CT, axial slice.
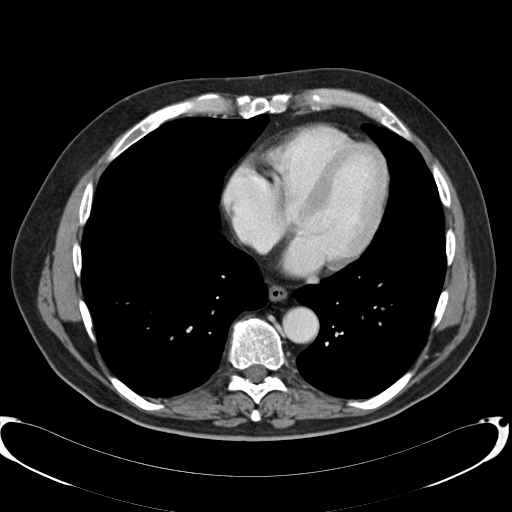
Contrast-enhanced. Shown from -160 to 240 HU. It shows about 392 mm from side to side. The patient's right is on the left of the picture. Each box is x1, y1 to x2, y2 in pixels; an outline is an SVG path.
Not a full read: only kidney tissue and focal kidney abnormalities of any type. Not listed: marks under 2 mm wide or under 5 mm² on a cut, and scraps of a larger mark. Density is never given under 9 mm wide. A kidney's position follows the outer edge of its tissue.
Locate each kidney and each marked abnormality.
No kidney is on this slice, which lies roughly 9 cm above the level of the kidneys.